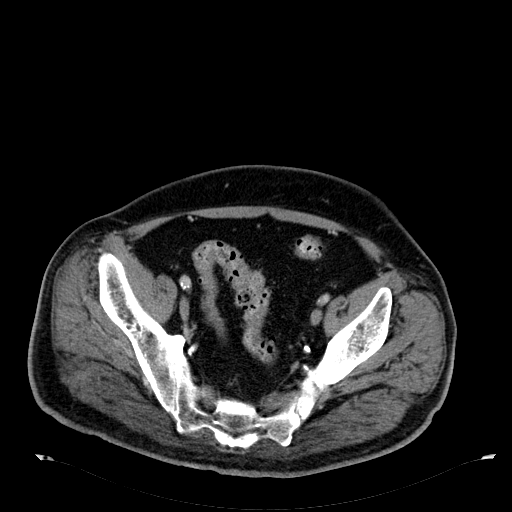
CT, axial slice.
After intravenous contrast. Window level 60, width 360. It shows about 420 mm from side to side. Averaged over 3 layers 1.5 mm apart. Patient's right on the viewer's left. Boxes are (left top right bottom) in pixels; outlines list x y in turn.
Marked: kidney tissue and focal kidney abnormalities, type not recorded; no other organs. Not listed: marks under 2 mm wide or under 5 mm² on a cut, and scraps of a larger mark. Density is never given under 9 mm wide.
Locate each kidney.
This slice is roughly 13 cm below the level of the kidneys and shows no kidney.
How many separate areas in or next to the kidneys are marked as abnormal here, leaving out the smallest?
None.